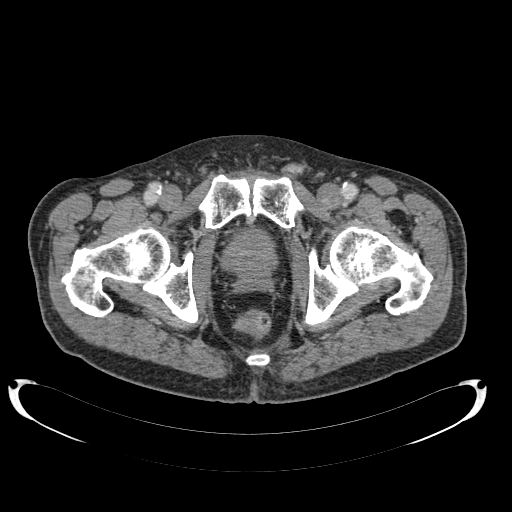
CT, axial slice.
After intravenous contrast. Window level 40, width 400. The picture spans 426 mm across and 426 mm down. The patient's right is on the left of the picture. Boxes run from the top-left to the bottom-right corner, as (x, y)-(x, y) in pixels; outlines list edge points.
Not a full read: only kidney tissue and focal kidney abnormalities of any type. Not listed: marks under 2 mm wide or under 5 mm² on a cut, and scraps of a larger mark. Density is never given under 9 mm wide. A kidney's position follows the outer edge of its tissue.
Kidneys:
This slice is about 18 cm below the level of the kidneys and shows no kidney.